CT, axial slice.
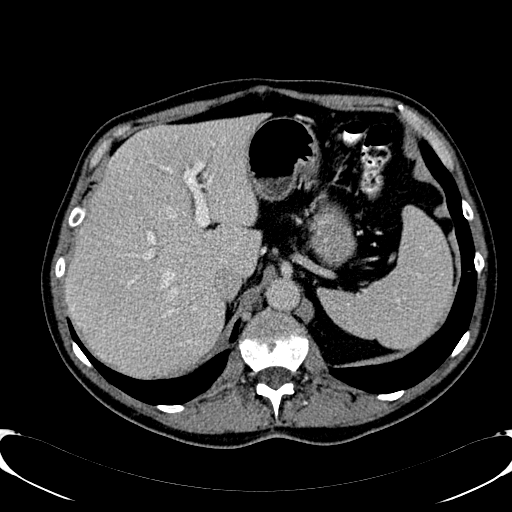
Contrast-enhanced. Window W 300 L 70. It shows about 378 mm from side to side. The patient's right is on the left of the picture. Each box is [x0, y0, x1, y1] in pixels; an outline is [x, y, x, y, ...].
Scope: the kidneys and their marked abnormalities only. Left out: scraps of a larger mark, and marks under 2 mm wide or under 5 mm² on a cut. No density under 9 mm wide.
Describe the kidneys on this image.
No kidney is on this slice, which lies less than 3 cm above the level of the kidney.